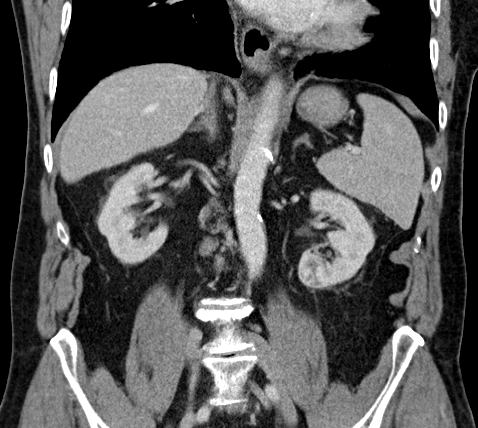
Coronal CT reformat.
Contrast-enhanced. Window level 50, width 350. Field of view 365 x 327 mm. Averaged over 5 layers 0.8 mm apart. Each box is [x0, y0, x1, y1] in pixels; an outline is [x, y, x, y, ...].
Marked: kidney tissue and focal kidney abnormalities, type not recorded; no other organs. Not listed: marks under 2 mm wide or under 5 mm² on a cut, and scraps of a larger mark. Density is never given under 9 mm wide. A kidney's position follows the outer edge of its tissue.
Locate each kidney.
The right renal parenchyma is at [96, 160, 170, 266]. Left kidney tissue: in two parts, [297, 248, 321, 266] and outline [319, 189, 330, 190, 350, 199, 362, 212, 374, 234, 375, 239, 374, 247, 367, 256, 363, 266, 349, 279, 332, 286, 326, 286, 331, 278, 331, 269, 329, 263, 334, 259, 337, 254, 329, 239, 329, 234, 337, 230, 342, 230, 344, 228, 337, 221, 327, 215, 321, 213, 314, 213, 312, 211, 311, 194, 315, 190].
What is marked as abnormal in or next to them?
- 26 x 26 mm focal abnormality of the left kidney, medial part, at [297, 256, 332, 290]; mean about 105 HU.
The right kidney shows no marked focal abnormality here.